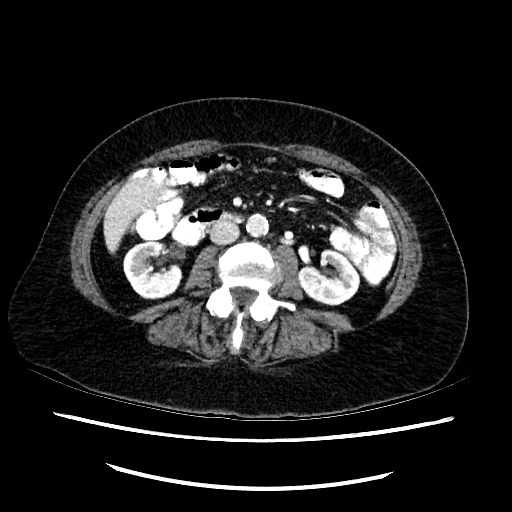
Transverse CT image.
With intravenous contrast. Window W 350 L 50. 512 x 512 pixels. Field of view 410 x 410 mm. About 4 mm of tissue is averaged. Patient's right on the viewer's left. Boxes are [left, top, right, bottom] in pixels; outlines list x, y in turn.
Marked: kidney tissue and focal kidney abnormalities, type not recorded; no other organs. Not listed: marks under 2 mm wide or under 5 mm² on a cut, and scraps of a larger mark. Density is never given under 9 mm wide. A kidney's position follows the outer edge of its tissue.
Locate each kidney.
Right kidney tissue: outline [147, 241, 159, 242, 163, 244, 161, 249, 161, 255, 152, 256, 149, 260, 148, 264, 153, 267, 158, 273, 163, 273, 170, 265, 177, 265, 182, 270, 182, 279, 175, 291, 169, 295, 159, 297, 156, 299, 146, 298, 138, 294, 126, 277, 123, 268, 124, 259, 128, 252, 134, 247], cut through its mid portion. Left kidney tissue: outline [327, 250, 337, 252, 346, 258, 359, 276, 359, 285, 357, 291, 349, 300, 339, 305, 324, 304, 311, 297, 302, 288, 299, 280, 299, 273, 302, 269, 306, 267, 317, 270, 325, 278, 335, 278, 338, 272, 328, 261, 324, 260, 321, 257, 322, 253].
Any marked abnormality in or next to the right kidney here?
No. No abnormality is recorded in the right kidney on this cut.
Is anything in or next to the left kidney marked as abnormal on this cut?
No. No abnormality is recorded in the left kidney on this cut.